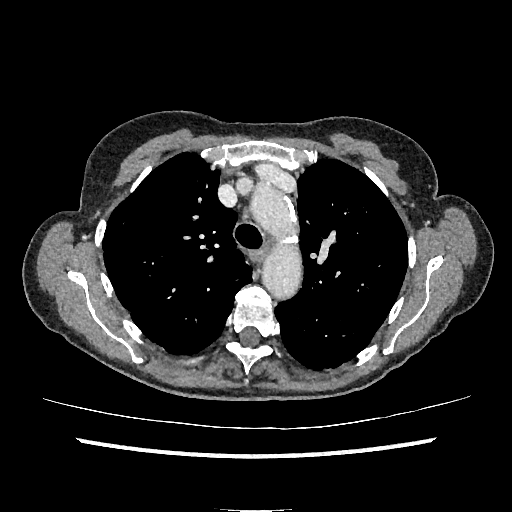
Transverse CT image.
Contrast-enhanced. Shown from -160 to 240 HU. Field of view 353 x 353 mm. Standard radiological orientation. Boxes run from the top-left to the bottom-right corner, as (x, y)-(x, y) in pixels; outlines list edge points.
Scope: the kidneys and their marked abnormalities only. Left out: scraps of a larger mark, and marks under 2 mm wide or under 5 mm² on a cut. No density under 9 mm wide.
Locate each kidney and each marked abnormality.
The slice lies above the level of the kidneys, by roughly 18 cm; no kidney tissue is cut.